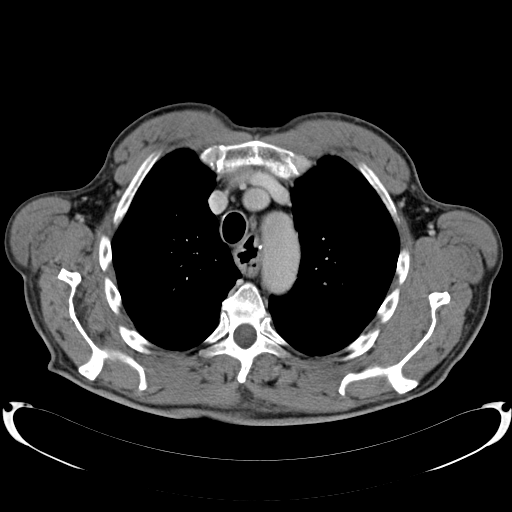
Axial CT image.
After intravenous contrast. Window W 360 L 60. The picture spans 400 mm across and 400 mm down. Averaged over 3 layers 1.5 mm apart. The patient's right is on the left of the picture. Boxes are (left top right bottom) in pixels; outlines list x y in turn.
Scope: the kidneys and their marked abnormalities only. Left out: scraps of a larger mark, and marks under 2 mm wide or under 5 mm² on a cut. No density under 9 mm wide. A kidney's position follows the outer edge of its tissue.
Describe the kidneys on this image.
The slice lies above the level of the kidneys, by about 16 cm; no kidney tissue is cut.